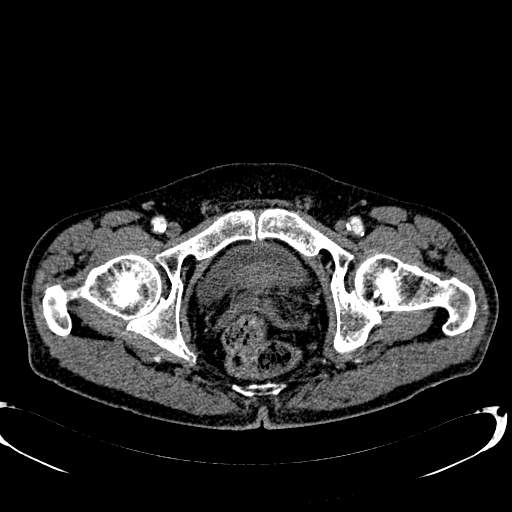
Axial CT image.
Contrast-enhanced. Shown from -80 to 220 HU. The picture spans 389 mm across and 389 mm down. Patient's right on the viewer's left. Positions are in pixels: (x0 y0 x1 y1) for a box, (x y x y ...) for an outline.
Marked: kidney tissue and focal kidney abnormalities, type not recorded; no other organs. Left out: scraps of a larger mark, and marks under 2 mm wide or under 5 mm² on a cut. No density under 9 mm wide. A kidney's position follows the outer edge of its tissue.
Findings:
No kidney is on this slice, which lies roughly 18 cm below the level of the kidney.